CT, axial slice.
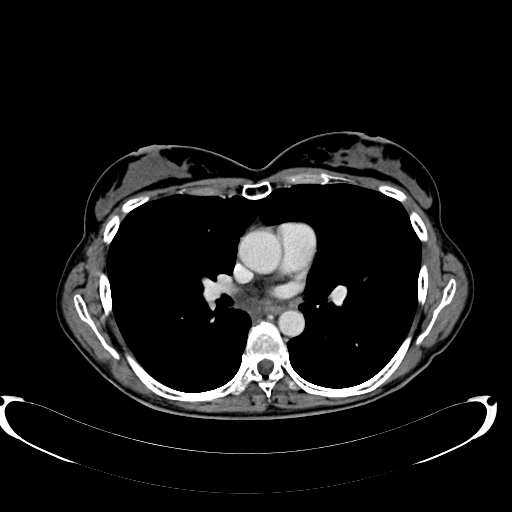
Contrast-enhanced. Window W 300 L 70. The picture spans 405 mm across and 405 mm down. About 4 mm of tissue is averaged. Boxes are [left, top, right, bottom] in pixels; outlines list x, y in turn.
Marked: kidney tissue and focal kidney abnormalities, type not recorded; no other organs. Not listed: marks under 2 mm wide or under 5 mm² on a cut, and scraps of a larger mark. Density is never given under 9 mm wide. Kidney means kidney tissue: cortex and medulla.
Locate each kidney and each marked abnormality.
This slice is about 14 cm above the level of the kidney and shows no kidney.